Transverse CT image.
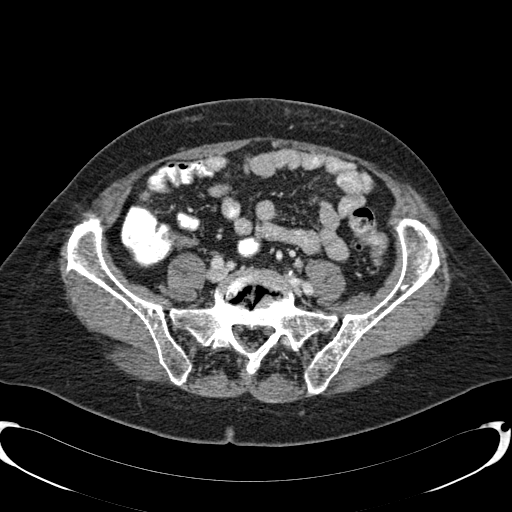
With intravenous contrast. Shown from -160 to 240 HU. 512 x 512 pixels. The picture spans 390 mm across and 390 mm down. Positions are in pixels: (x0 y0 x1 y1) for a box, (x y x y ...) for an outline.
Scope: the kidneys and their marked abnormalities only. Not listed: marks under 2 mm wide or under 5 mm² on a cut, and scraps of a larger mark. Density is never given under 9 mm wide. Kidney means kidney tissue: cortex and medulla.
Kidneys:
The slice lies below the level of the kidney, by about 6 cm; no kidney tissue is cut.